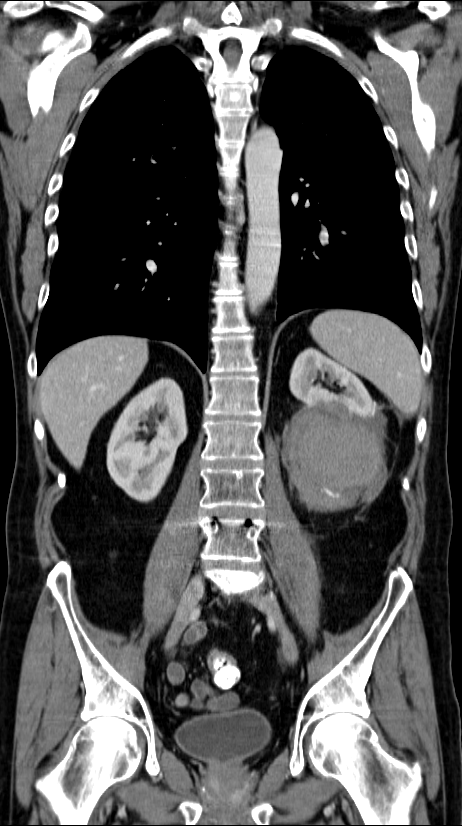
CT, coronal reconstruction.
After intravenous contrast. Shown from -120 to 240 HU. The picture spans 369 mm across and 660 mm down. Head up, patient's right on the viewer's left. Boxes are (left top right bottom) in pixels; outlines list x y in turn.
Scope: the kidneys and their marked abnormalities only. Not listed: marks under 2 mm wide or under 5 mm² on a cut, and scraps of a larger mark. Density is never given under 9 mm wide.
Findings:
Right kidney (105 375 189 504). Left kidney tissue: outline (307 348 314 348 320 351 339 363 341 366 344 366 347 370 350 370 367 389 373 402 380 406 379 411 376 412 374 415 366 415 360 417 359 413 355 413 353 411 346 409 344 405 345 402 343 400 326 400 319 402 314 406 303 404 292 393 290 388 290 379 291 370 297 355).
| Finding | Site and notes | Size | Density | Location |
|---|---|---|---|---|
| lesion, left kidney | - | 9.5 x 9.1 cm | attenuation near 60 HU, hypodense to the adjacent parenchyma (125 HU) | outline (325 400 344 400 346 408 356 413 360 413 361 417 365 415 373 415 375 413 374 412 379 411 385 420 386 426 386 433 383 439 383 459 386 465 386 482 384 486 372 501 366 502 363 499 363 497 361 496 355 502 354 505 348 508 334 511 312 510 308 508 305 502 298 494 296 488 291 485 291 477 289 475 287 466 283 458 284 432 289 421 291 421 294 418 301 406 313 406 318 402) |
The right kidney shows no marked lesion here.